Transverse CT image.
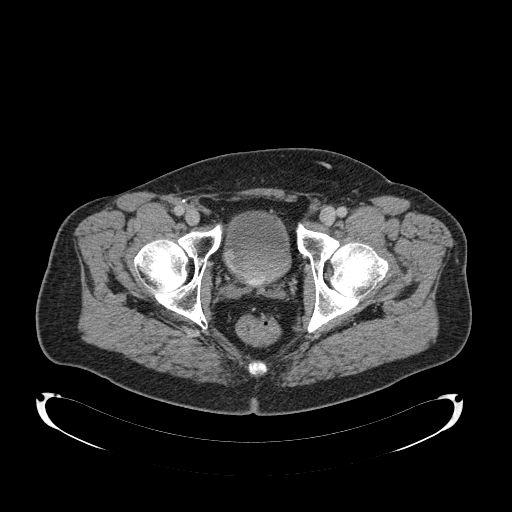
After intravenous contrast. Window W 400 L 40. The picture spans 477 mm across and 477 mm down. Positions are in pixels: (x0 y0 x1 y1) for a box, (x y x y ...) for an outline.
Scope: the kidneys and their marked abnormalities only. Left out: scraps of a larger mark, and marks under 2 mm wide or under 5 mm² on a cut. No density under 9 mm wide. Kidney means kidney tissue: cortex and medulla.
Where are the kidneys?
The slice lies below the level of the kidneys, by about 20 cm; no kidney tissue is cut.
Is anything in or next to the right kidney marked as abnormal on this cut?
No.
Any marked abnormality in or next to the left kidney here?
No.